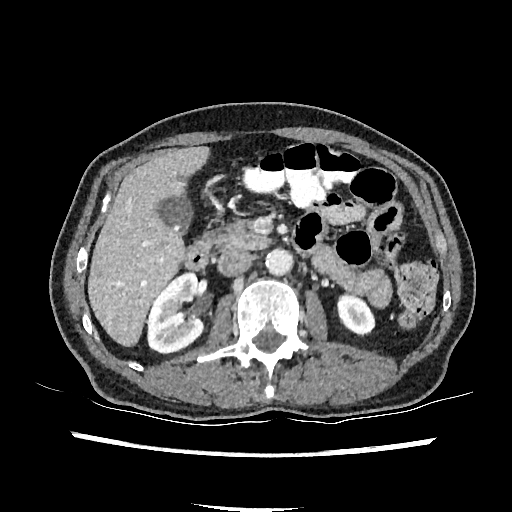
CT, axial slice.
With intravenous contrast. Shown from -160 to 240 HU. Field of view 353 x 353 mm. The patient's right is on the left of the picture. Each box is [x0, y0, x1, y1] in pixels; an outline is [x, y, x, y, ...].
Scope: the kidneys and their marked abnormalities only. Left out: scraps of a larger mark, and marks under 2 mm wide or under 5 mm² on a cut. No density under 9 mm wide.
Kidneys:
Right kidney tissue: outline [186, 273, 194, 273, 194, 275, 196, 276, 198, 282, 198, 294, 195, 297, 195, 299, 194, 297, 193, 300, 190, 302, 185, 302, 178, 308, 178, 317, 180, 321, 182, 315, 185, 321, 188, 321, 191, 316, 194, 316, 195, 318, 199, 318, 203, 323, 202, 332, 191, 344, 185, 347, 183, 350, 178, 350, 171, 353, 159, 353, 159, 351, 152, 350, 149, 347, 149, 313, 151, 312, 152, 306, 154, 305, 155, 299, 160, 295, 162, 290, 171, 281], at the level of its middle third. Left kidney tissue: outline [345, 294, 348, 294, 349, 296, 358, 297, 359, 299, 363, 300, 368, 308, 370, 309, 370, 311, 373, 313, 374, 328, 368, 334, 357, 334, 356, 332, 351, 331, 344, 325, 342, 320, 339, 318, 338, 312, 339, 297, 344, 296], cut through its lower third.
No abnormality is recorded in either kidney on this cut.